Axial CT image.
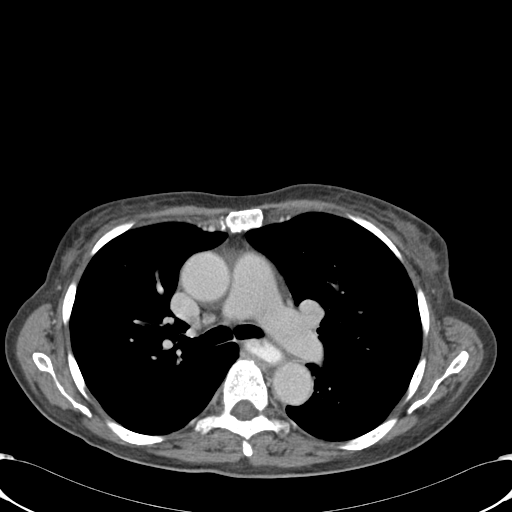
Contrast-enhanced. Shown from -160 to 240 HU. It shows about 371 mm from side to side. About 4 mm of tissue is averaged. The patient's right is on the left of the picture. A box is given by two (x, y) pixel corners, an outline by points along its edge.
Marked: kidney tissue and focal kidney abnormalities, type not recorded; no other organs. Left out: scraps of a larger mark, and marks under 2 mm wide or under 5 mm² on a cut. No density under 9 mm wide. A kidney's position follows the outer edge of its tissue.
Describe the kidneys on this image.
No kidney is on this slice, which lies about 19 cm above the level of the kidneys.